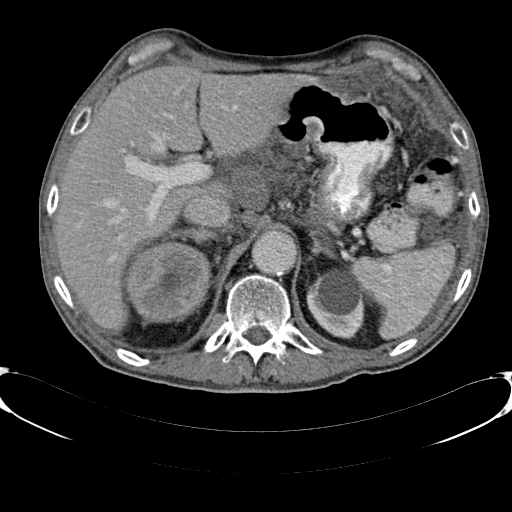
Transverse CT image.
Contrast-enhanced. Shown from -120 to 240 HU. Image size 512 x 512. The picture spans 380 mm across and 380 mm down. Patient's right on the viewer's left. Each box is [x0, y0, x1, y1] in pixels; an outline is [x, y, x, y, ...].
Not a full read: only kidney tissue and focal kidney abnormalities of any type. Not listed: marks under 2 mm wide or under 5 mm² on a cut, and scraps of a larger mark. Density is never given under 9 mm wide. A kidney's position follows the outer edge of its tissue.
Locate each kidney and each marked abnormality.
Right kidney tissue: [124, 242, 210, 323]. Left kidney tissue: outline [321, 276, 322, 278, 317, 289, 317, 296, 321, 305, 326, 310, 340, 316, 348, 315, 355, 309, 361, 296, 363, 297, 363, 315, 353, 336, 346, 338, 334, 336, 325, 331, 312, 316, 308, 308, 307, 295, 310, 287]; the slice crosses its upper pole.
- The left kidney has a lesion of 37 x 32 mm, anterior part, at [316, 268, 362, 317]; about 10 HU inside, close to water in density, darker than the nearby kidney tissue (about 105 HU).
No focal abnormality is marked in the right kidney on this image.